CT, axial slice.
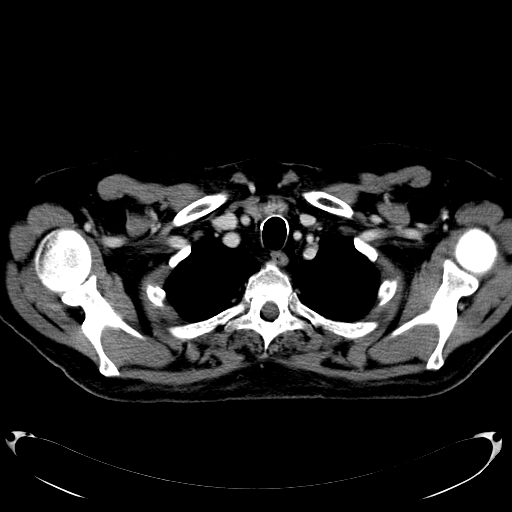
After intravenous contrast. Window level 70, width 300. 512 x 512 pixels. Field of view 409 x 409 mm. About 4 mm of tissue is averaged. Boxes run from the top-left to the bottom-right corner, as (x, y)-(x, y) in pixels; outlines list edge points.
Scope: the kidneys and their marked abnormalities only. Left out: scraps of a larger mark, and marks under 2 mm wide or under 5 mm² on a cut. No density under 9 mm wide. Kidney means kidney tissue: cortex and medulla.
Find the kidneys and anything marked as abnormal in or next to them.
No kidney is on this slice, which lies roughly 23 cm above the level of the kidneys.